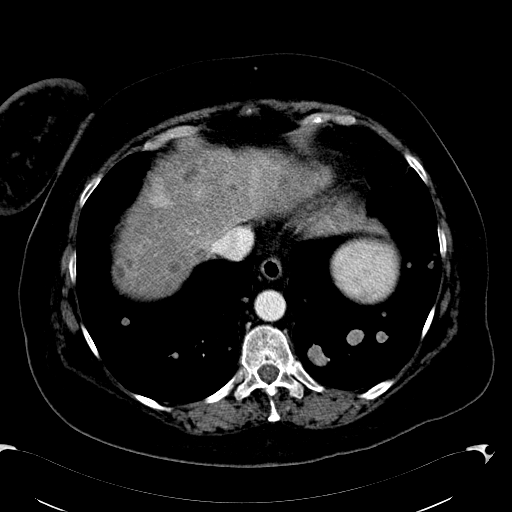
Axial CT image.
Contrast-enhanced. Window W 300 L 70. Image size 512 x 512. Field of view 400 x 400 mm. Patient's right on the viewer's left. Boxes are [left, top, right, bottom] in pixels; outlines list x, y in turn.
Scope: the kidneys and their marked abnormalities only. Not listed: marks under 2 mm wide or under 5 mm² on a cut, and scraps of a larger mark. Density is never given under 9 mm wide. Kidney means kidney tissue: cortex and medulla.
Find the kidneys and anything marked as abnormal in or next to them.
No kidney is on this slice, which lies about 3 cm above the level of the kidneys.